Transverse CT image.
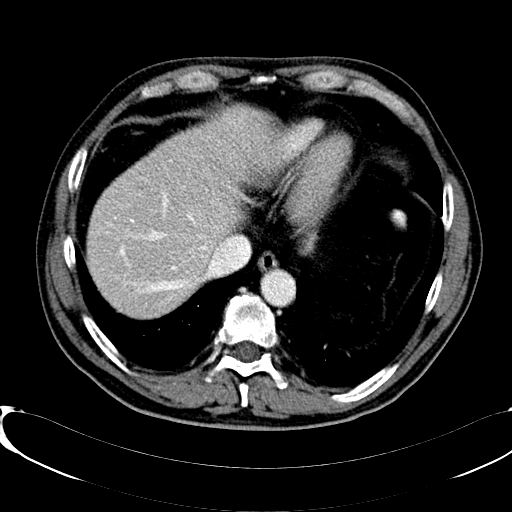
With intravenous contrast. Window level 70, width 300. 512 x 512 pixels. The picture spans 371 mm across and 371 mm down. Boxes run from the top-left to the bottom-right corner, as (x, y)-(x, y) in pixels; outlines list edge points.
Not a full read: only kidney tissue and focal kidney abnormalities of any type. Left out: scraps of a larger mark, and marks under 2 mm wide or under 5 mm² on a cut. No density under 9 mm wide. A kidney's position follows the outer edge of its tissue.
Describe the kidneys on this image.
No kidney is on this slice, which lies about 6 cm above the level of the kidneys.